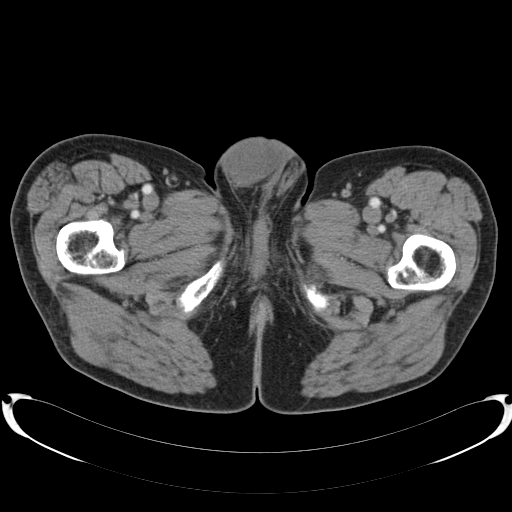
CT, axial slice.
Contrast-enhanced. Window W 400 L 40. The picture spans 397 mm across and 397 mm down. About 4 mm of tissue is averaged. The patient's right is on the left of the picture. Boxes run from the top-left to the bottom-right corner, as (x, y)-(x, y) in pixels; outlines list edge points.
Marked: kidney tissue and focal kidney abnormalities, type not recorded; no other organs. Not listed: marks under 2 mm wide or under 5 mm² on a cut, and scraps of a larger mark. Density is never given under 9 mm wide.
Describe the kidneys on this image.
This slice is about 24 cm below the level of the kidneys and shows no kidney.